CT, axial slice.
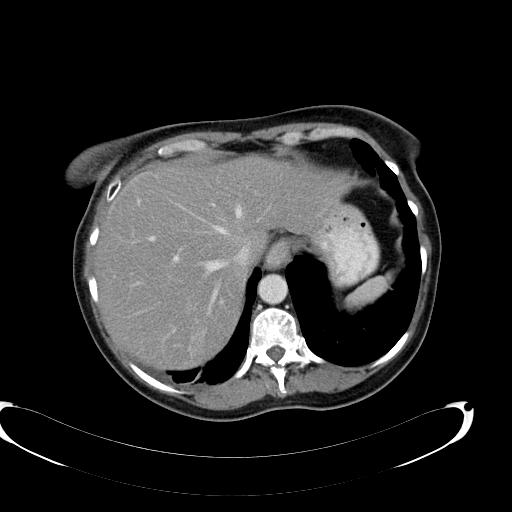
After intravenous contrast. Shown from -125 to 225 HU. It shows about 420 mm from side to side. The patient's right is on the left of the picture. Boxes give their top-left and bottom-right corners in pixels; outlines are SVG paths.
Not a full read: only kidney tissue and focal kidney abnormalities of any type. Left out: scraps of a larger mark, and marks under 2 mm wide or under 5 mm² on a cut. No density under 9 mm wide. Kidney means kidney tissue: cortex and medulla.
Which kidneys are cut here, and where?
The slice lies above the level of the kidneys, by roughly 3 cm; no kidney tissue is cut.
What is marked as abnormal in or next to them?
None.